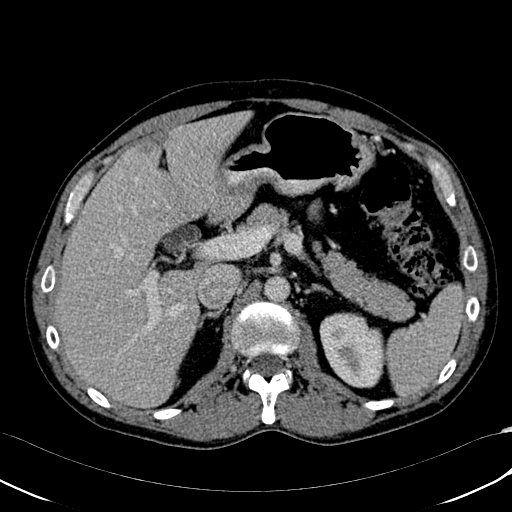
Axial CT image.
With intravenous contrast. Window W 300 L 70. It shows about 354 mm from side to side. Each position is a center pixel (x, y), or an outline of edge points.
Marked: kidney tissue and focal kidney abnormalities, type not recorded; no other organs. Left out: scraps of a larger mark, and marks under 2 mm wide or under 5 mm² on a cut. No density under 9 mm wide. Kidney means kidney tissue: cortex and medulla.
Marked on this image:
The right kidney ends at about this level. Left kidney tissue: outline (338, 314) (353, 314) (356, 317) (362, 318) (365, 321) (368, 331) (372, 331) (374, 329) (378, 329) (380, 331) (383, 346) (383, 360) (381, 366) (381, 373) (374, 385) (375, 387) (358, 388) (350, 385) (347, 381) (335, 372) (330, 364) (330, 361) (326, 356) (325, 349) (321, 339) (321, 324) (326, 319), cut through its upper pole.
The left kidney shows no marked focal abnormality here.